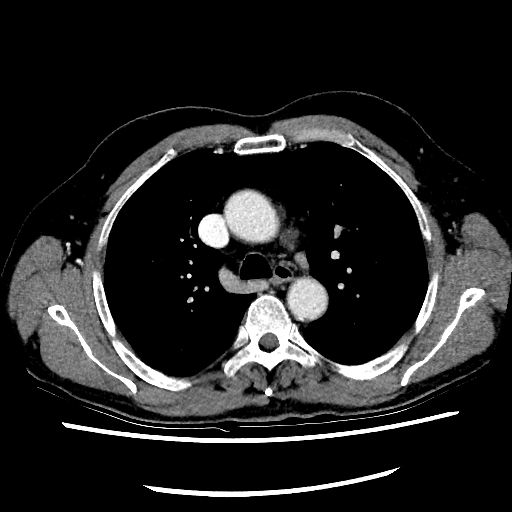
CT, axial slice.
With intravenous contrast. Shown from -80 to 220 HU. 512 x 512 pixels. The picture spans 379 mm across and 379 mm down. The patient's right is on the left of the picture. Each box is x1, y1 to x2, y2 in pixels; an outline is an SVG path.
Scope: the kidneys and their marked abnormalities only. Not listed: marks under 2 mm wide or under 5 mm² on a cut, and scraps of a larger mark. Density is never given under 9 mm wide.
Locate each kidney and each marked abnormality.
The slice lies above the level of the kidneys, by about 20 cm; no kidney tissue is cut.